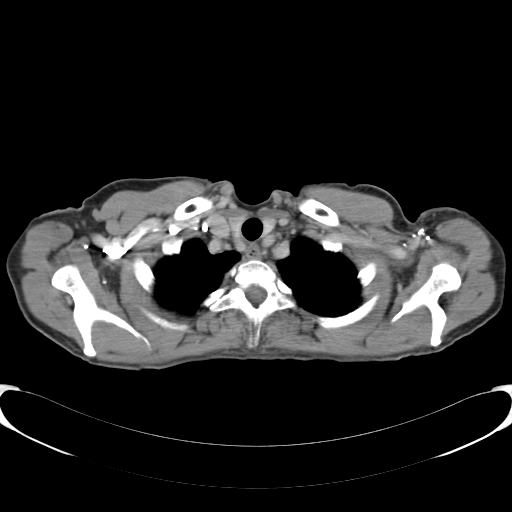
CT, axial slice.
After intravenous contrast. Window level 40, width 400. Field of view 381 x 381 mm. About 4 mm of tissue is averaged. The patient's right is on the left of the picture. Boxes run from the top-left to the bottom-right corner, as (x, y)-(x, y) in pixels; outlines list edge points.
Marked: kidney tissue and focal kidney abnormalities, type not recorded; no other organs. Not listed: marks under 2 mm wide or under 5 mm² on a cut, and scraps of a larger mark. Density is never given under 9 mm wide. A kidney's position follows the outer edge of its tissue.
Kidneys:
The slice lies above the level of the kidneys, by about 23 cm; no kidney tissue is cut.